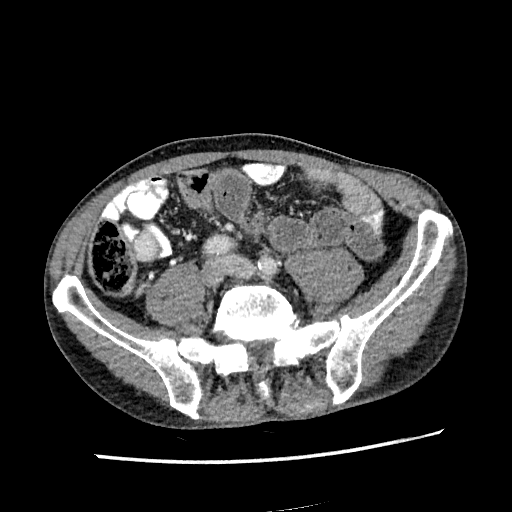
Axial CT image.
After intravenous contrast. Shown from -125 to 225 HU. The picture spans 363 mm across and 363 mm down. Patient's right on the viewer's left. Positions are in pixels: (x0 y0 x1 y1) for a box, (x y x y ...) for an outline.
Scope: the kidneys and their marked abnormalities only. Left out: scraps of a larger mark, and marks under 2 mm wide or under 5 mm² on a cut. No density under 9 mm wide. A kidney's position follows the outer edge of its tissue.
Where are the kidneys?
The slice lies below the level of the kidneys, by about 3 cm; no kidney tissue is cut.
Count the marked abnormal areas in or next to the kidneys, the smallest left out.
None.